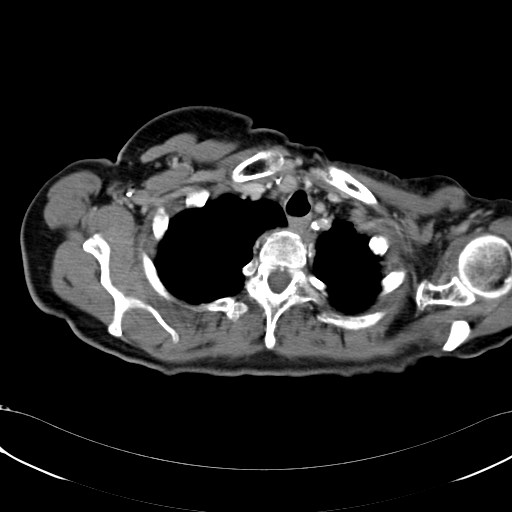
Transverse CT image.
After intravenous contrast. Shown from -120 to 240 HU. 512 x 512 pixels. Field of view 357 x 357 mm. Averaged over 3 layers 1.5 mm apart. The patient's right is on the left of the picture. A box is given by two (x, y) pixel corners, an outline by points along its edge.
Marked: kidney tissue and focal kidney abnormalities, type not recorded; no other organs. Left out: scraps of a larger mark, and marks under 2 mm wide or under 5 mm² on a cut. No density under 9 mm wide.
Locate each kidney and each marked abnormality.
The slice lies above the level of the kidneys, by roughly 26 cm; no kidney tissue is cut.